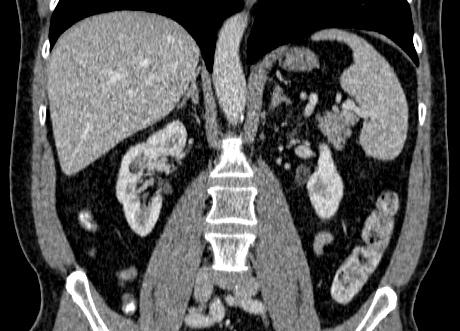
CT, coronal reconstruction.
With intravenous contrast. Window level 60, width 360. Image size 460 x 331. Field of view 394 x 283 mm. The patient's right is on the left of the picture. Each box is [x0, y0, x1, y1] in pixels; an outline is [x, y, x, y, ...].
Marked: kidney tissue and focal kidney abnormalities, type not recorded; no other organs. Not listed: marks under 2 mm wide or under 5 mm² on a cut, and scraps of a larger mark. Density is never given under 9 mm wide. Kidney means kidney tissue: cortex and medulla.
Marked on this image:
The right renal parenchyma is at [115, 119, 189, 239]. The left renal parenchyma is at [306, 142, 345, 221].
12 x 10 mm abnormality of the right kidney, middle third, at [127, 161, 143, 175]; mean about 20 HU, hypodense to the adjacent parenchyma (140 HU).
No focal abnormality is marked in the left kidney on this image.